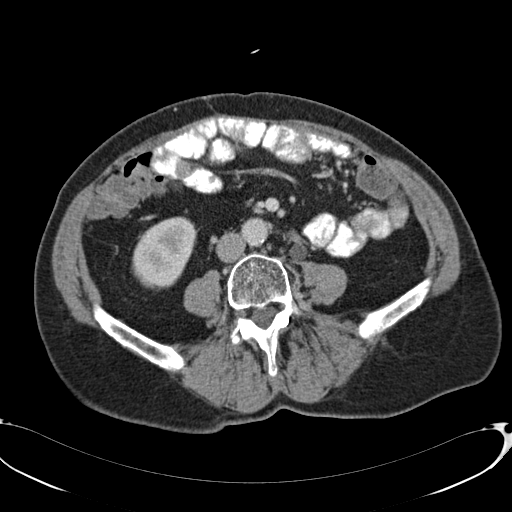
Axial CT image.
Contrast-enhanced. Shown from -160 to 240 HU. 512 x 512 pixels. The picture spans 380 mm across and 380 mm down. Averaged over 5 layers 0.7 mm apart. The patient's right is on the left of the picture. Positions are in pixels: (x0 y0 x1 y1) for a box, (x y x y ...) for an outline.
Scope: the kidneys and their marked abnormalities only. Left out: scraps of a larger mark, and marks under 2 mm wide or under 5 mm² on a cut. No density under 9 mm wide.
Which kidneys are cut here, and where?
The right renal parenchyma is at (131 215 197 288). The left kidney is not seen on this cut.
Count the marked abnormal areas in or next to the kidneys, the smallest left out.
None.
No focal abnormality is recorded in the right kidney on this cut.